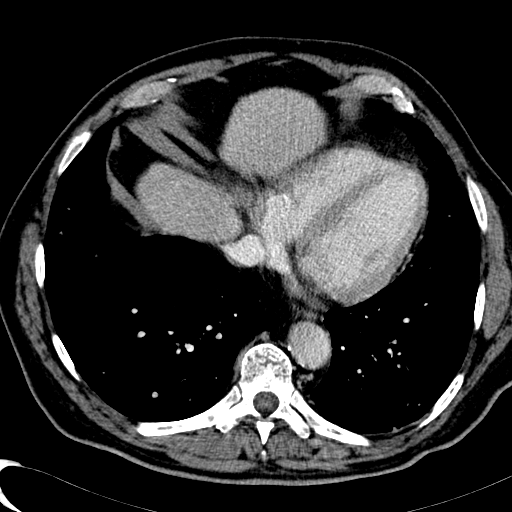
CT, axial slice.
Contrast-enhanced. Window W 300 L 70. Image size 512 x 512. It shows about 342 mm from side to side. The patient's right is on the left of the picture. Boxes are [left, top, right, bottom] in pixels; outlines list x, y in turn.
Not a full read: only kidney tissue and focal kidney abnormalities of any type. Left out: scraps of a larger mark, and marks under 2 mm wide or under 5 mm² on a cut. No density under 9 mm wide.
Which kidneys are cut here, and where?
The slice lies above the level of the kidneys, by roughly 8 cm; no kidney tissue is cut.
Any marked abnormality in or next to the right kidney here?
No.
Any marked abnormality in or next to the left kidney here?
No.